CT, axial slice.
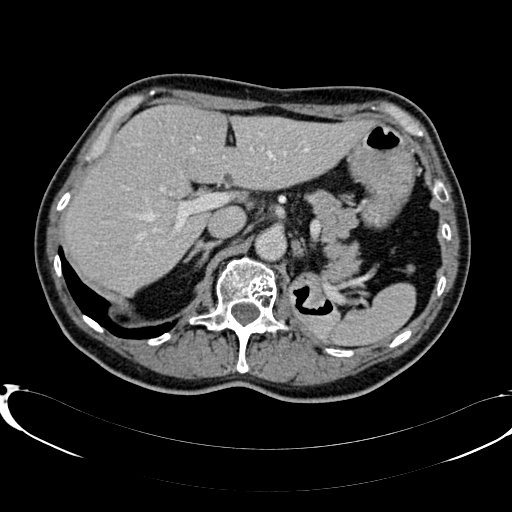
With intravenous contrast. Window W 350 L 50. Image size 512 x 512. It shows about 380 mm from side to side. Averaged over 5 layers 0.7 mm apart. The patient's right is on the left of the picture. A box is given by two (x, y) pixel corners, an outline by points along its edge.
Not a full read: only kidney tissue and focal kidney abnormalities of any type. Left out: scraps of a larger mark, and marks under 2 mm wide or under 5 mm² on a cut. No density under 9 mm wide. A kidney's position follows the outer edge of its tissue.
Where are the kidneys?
No kidney is on this slice, which lies roughly 3 cm above the level of the kidney.
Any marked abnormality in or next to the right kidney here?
No.
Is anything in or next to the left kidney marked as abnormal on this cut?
No.